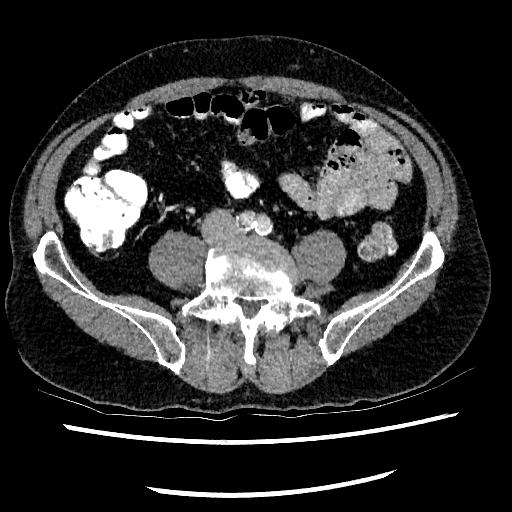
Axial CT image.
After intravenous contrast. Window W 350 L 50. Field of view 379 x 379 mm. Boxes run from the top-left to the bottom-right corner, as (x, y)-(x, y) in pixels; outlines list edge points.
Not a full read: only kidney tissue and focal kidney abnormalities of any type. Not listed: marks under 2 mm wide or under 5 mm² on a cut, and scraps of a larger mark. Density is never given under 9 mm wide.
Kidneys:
No kidney is on this slice, which lies roughly 6 cm below the level of the kidneys.